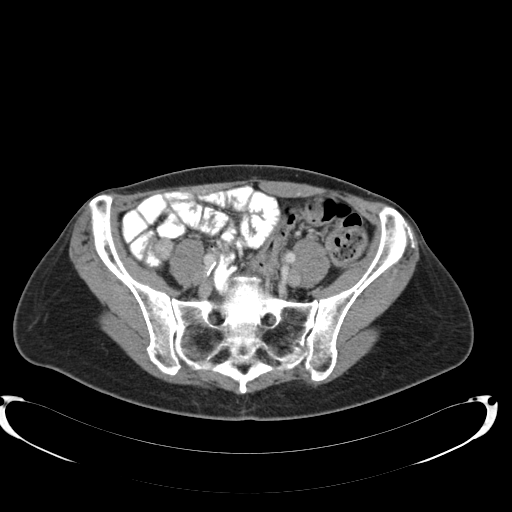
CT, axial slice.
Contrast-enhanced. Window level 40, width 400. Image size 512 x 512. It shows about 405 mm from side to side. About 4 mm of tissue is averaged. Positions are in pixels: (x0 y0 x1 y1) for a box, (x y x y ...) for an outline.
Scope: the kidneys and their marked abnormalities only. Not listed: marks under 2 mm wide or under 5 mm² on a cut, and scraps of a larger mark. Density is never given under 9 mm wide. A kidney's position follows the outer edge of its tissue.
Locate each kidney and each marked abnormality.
No kidney is on this slice, which lies about 8 cm below the level of the kidney.